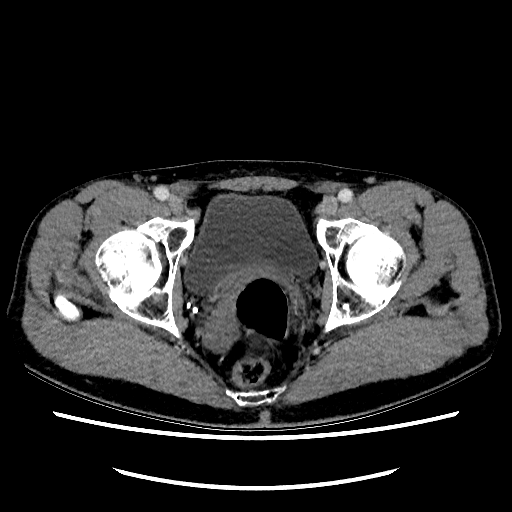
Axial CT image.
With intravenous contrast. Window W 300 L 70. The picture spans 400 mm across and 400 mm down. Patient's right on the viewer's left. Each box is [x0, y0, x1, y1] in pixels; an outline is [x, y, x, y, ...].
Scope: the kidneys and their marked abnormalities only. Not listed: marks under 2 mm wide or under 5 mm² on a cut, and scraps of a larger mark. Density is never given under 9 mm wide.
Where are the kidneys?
The slice lies below the level of the kidneys, by about 19 cm; no kidney tissue is cut.
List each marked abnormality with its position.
None.